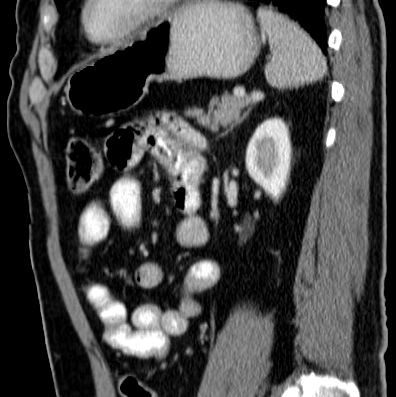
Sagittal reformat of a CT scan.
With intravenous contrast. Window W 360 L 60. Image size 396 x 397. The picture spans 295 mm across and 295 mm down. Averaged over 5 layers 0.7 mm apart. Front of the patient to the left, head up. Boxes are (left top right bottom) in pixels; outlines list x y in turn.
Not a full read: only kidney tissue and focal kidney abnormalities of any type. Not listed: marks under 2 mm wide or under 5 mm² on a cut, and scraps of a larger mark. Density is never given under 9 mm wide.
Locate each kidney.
Left kidney tissue: (243 115 293 202).
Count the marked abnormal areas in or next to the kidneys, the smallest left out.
None.
No focal lesion is recorded in the left kidney on this cut.